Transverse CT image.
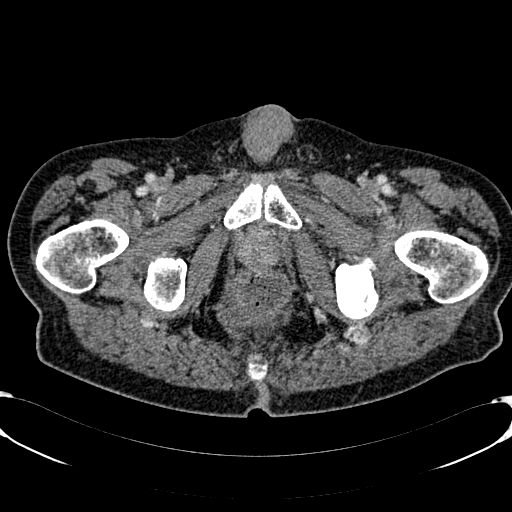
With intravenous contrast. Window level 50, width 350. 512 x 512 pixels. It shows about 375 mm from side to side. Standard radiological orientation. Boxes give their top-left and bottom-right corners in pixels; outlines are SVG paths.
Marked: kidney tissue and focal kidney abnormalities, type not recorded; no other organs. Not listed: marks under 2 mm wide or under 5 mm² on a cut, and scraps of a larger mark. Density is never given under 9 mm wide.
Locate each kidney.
No kidney is on this slice, which lies roughly 20 cm below the level of the kidneys.
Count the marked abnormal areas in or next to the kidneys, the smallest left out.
None.